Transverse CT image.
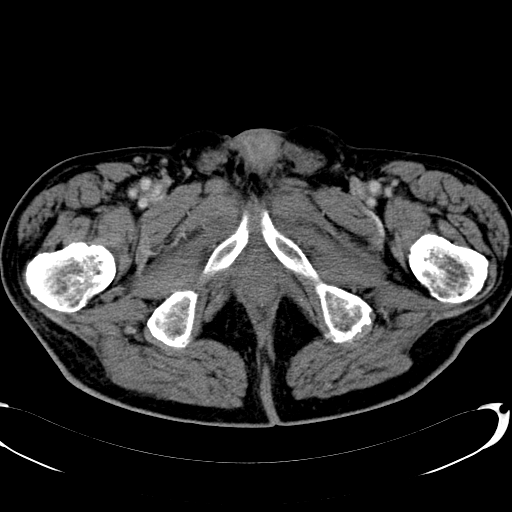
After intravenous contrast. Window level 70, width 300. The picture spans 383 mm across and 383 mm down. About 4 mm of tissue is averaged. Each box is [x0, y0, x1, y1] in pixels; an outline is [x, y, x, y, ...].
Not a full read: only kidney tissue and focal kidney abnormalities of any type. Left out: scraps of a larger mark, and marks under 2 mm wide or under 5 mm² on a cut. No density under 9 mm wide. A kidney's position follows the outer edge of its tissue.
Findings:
No kidney is on this slice, which lies roughly 15 cm below the level of the kidneys.